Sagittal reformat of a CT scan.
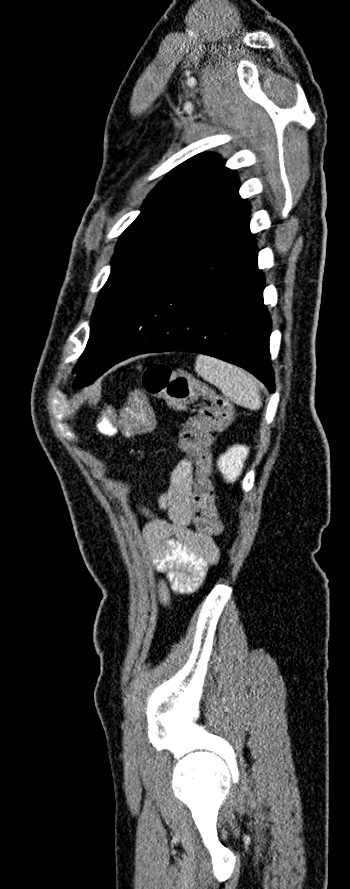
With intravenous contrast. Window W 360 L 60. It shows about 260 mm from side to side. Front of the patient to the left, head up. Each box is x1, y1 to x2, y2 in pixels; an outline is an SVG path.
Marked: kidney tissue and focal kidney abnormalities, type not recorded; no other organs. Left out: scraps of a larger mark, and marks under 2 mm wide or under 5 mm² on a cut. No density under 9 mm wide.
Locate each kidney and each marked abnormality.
Left kidney x1=216 y1=444 x2=250 y2=480.
No lesion is recorded in the left kidney on this cut.